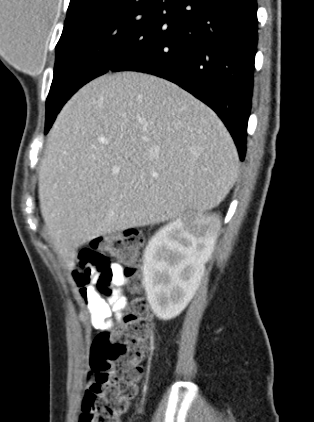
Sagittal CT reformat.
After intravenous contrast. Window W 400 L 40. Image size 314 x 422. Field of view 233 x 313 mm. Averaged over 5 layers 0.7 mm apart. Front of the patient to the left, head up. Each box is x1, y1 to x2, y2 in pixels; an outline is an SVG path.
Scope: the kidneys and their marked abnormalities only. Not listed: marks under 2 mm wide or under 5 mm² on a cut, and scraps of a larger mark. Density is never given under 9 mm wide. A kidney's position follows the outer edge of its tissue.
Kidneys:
Right kidney tissue: outline M200 212L213 213L217 215L220 219V226L215 241L213 256L206 265V274L204 276L202 284L190 303L181 313L175 317L171 319H161L153 312L146 297V292L143 284L142 266L144 262L146 246L150 239L160 228L180 215L183 216L182 218L185 223V229L188 230L191 234L196 236L198 234V219Z.
| Finding and side | Description | Size on this cut | Attenuation | Position |
|---|---|---|---|---|
| abnormality, right kidney | - | 18 mm | average density 75 HU, lower than the kidney tissue beside it (about 115 HU) | x1=181 y1=212 x2=200 y2=237 |